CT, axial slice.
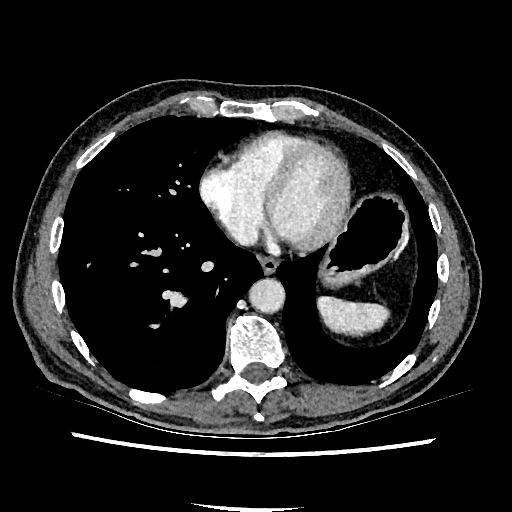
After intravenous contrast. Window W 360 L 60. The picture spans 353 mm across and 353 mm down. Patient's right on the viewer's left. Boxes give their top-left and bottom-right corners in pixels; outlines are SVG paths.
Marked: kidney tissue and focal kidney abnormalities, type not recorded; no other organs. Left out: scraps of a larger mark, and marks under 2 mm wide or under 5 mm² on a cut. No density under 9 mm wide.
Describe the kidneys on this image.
This slice is about 6 cm above the level of the kidneys and shows no kidney.